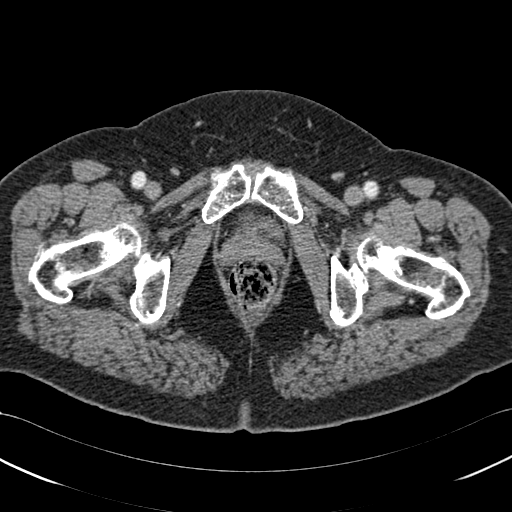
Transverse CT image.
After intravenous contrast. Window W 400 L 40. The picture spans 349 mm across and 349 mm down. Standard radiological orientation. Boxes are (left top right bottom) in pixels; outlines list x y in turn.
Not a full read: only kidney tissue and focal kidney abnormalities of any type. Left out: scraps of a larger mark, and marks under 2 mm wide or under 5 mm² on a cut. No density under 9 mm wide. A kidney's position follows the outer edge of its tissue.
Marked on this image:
The slice lies below the level of the kidneys, by about 18 cm; no kidney tissue is cut.